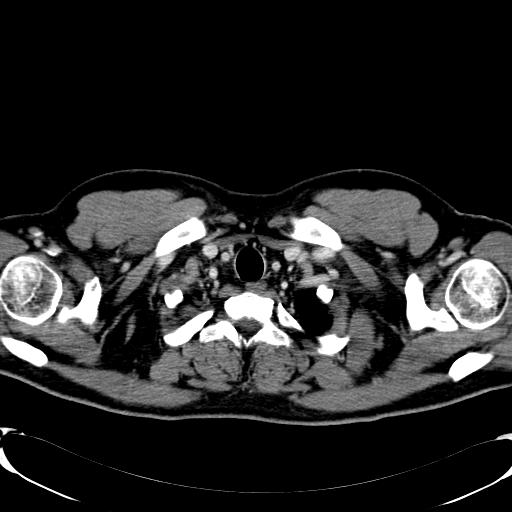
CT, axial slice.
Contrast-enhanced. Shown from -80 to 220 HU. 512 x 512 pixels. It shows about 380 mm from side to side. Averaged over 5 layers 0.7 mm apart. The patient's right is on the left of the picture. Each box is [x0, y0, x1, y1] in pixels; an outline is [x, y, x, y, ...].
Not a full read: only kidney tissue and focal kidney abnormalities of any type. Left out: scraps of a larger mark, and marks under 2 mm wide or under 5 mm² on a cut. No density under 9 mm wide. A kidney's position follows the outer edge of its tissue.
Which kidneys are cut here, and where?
No kidney is on this slice, which lies about 24 cm above the level of the kidneys.
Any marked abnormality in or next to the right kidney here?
No.
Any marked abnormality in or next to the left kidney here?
No.